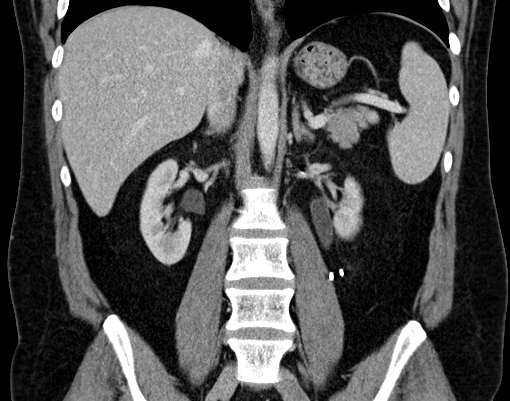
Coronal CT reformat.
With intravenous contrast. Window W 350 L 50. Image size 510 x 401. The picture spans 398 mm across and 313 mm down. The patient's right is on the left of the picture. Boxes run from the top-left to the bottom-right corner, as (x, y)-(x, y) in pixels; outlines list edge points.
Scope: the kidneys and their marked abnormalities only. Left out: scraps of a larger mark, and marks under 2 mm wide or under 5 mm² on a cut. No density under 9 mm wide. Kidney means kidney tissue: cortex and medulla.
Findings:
Right kidney tissue: outline (171, 159) (176, 161) (177, 171) (171, 187) (162, 202) (162, 221) (167, 227) (167, 231) (173, 233) (177, 230) (181, 220) (187, 220) (191, 224) (191, 235) (189, 245) (184, 256) (177, 263) (167, 266) (155, 258) (152, 251) (149, 249) (145, 242) (140, 229) (140, 209) (150, 176) (162, 162). Left kidney tissue: outline (348, 178) (353, 179) (359, 185) (361, 190) (363, 197) (363, 207) (360, 215) (362, 217) (362, 222) (360, 224) (358, 232) (351, 239) (342, 239) (338, 236) (333, 227) (333, 216) (341, 204) (344, 192) (344, 182).
No abnormality is recorded in either kidney on this cut.